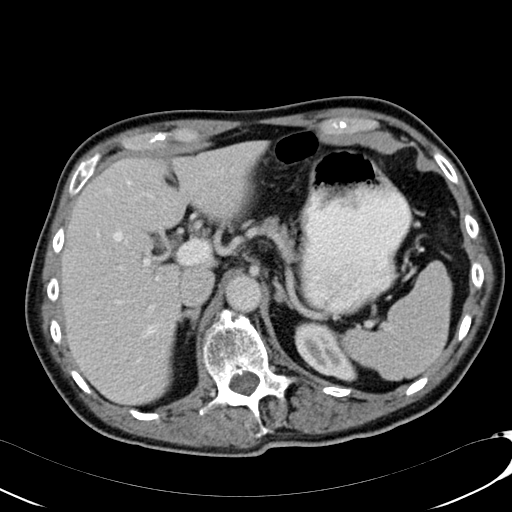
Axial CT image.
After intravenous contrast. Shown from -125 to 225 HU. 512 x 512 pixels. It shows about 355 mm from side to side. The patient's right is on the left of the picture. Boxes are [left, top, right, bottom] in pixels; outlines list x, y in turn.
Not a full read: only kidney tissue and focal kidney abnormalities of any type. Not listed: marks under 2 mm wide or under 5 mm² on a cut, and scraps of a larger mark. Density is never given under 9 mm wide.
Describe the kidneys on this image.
The right kidney is not seen on this cut. The left renal parenchyma is at [294, 323, 359, 383], cut through its upper pole.
No focal abnormality is marked in the left kidney on this image.